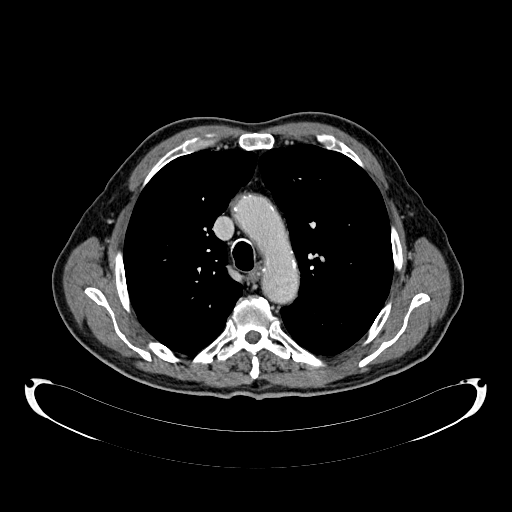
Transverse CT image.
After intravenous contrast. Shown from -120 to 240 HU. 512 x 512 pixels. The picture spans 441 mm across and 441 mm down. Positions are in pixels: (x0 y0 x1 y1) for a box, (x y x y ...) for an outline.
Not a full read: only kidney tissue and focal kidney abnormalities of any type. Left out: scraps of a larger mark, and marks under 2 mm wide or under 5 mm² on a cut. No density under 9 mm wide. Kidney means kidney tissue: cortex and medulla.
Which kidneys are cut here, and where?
The slice lies above the level of the kidneys, by roughly 18 cm; no kidney tissue is cut.
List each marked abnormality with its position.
None.